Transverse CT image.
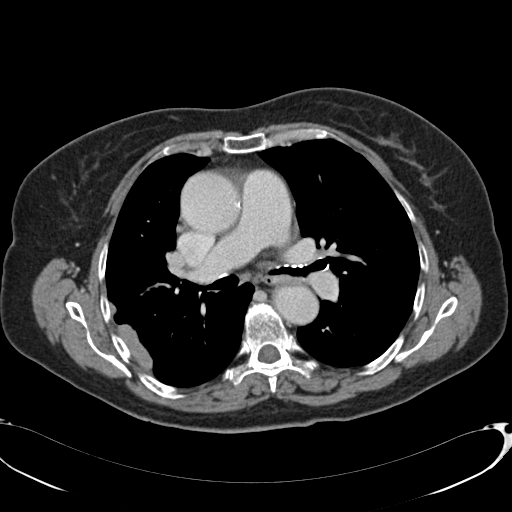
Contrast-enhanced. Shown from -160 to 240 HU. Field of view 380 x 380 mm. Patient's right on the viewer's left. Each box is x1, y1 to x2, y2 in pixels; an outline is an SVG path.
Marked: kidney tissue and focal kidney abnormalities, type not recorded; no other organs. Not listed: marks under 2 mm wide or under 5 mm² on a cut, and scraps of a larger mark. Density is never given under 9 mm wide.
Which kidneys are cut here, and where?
No kidney is on this slice, which lies about 15 cm above the level of the kidneys.
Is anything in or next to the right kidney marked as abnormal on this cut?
No.
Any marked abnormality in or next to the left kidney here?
No.